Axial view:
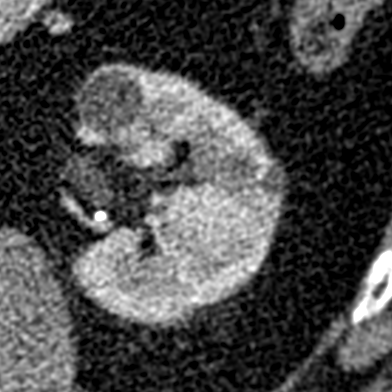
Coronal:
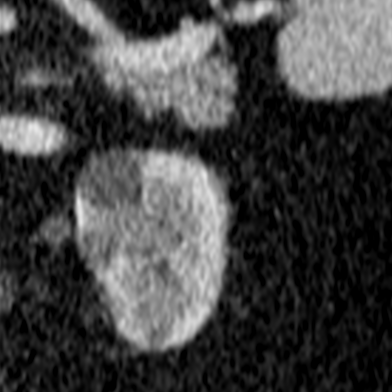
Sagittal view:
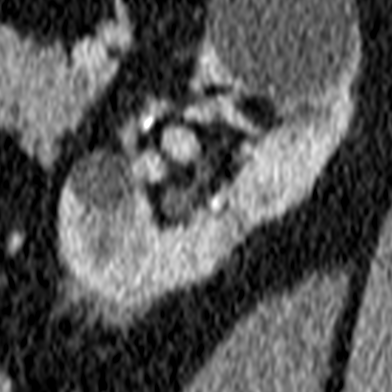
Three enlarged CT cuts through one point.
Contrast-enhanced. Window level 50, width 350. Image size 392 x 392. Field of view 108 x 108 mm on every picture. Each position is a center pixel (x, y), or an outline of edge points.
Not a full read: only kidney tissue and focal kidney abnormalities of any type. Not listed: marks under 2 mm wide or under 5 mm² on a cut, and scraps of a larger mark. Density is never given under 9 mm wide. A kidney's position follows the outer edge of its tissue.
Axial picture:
Left kidney tissue: outline (135, 68) (184, 82) (224, 105) (237, 118) (241, 119) (255, 133) (271, 165) (258, 180) (258, 184) (271, 192) (283, 190) (284, 193) (281, 225) (272, 240) (266, 260) (255, 277) (229, 297) (223, 297) (193, 310) (183, 306) (179, 312) (181, 316) (176, 320) (134, 320) (124, 317) (97, 302) (86, 291) (74, 270) (77, 258) (83, 252) (117, 232) (133, 232) (136, 237) (134, 238) (139, 241) (140, 251) (146, 257) (155, 254) (164, 242) (165, 221) (168, 215) (181, 205) (182, 198) (196, 181) (199, 171) (196, 160) (193, 157) (193, 152) (183, 144) (174, 144) (171, 141) (166, 144) (157, 144) (150, 138) (116, 137) (117, 132) (133, 123) (142, 105) (142, 89) (132, 72), cut through its middle third.
- The left kidney has an abnormality of 20 by 17 mm, anteromedial part, at center (111, 102); about 5 HU inside, close to water in density, lower than the kidney tissue beside it (about 95 HU).
- Abnormality of the left kidney, at center (184, 311); smaller than 5 mm in this plane.
- Left renal abnormality, at center (238, 165); only its edge is cut here.
- The left kidney has an abnormality of 9 by 7 mm, at center (273, 179).
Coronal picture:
Left kidney tissue: outline (137, 150) (189, 154) (202, 161) (209, 167) (222, 190) (227, 214) (219, 299) (209, 316) (208, 322) (188, 344) (173, 351) (160, 350) (172, 327) (166, 324) (159, 325) (151, 332) (150, 342) (157, 346) (157, 351) (154, 352) (140, 350) (132, 345) (125, 335) (120, 334) (114, 316) (109, 310) (100, 278) (96, 272) (106, 268) (109, 264) (111, 256) (118, 246) (116, 235) (112, 232) (77, 232) (78, 196) (95, 209) (137, 209) (140, 207) (142, 175) (146, 164) (137, 160) (134, 153).
The left kidney has an abnormality of 20 by 18 mm, medial part, at center (112, 180).
The left kidney has an abnormality of 12 by 11 mm, medial part, at center (99, 250).
Left renal abnormality, at center (160, 335); only its edge is cut here.
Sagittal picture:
Left kidney tissue: in two parts, outline (353, 67) (356, 72) (353, 81) (351, 115) (345, 137) (338, 142) (336, 148) (329, 154) (320, 174) (306, 192) (281, 214) (258, 225) (247, 227) (244, 221) (245, 213) (241, 210) (235, 211) (235, 226) (241, 232) (241, 236) (235, 240) (221, 261) (205, 276) (161, 294) (156, 301) (148, 304) (136, 314) (123, 315) (118, 318) (103, 314) (90, 299) (76, 290) (60, 245) (61, 198) (64, 189) (73, 198) (90, 210) (127, 210) (133, 206) (136, 200) (140, 200) (145, 211) (152, 217) (151, 223) (157, 231) (163, 235) (173, 231) (185, 231) (211, 211) (223, 210) (229, 206) (243, 163) (244, 151) (259, 130) (268, 128) (273, 124) (275, 120) (273, 111) (276, 108) (285, 112) (302, 110) (310, 97) (322, 94) and center (230, 70).
20 by 16 mm abnormality of the left kidney, anterior part, at center (102, 182).
The left kidney has an abnormality of 9 by 8 mm, anterior lower third, at center (103, 243).
Left renal abnormality, outline (209, 0) (354, 0) (356, 10) (356, 56) (353, 66) (330, 89) (321, 95) (311, 97) (303, 110) (297, 112) (281, 111) (268, 97) (248, 89) (221, 62) (209, 39) (206, 28); cut off by the picture's edge.
The left kidney has an abnormality of 6 by 4 mm, posterior part, at center (239, 220).
Axial center (111, 102), coronal center (112, 180) and sagittal center (102, 182) show the same abnormality: left kidney, anteromedial part, at the junction of the lower third and middle third, 19 mm wide, 18 mm deep and 17 mm tall on these cuts.